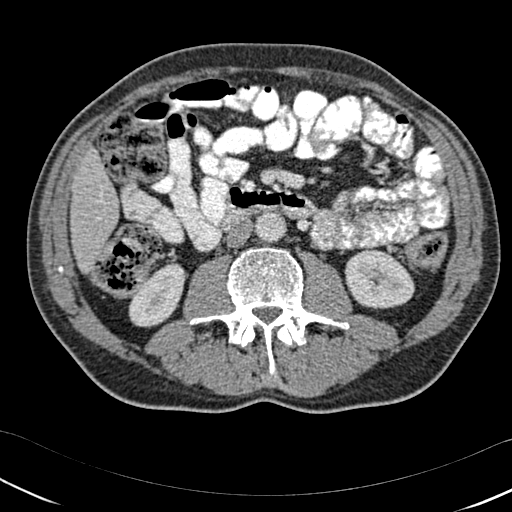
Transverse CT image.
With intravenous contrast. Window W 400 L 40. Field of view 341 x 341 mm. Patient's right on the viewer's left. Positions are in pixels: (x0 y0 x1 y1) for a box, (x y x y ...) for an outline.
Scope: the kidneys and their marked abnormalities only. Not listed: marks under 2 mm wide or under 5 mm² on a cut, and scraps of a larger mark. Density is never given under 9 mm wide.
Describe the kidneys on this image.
Right kidney tissue: (129 262 187 328), at the level of its lower pole. The left renal parenchyma is at (345 249 416 310); the slice crosses its lower pole.
No lesion is recorded in either kidney on this cut.